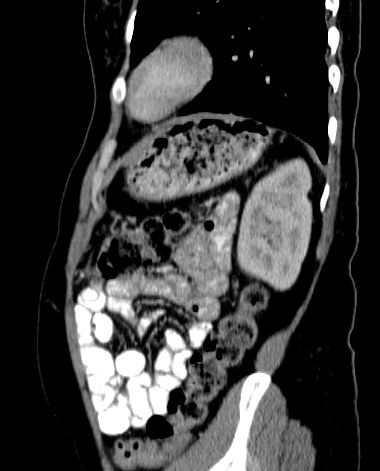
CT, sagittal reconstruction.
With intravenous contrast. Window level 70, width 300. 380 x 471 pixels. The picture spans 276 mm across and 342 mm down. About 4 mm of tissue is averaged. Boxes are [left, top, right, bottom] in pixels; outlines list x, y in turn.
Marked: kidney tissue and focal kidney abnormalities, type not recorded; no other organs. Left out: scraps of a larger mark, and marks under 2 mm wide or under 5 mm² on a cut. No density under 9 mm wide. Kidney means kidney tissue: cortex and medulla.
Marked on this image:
Left kidney tissue: outline [294, 158, 301, 158, 306, 162, 311, 176, 311, 187, 308, 193, 308, 198, 310, 200, 310, 205, 313, 212, 311, 222, 311, 237, 310, 243, 307, 247, 307, 254, 302, 263, 302, 268, 299, 277, 289, 289, 285, 291, 277, 291, 265, 281, 248, 276, 241, 269, 237, 254, 238, 233, 241, 225, 242, 215, 249, 194, 262, 179, 278, 169, 287, 161].
No focal abnormality is recorded in the left kidney on this cut.